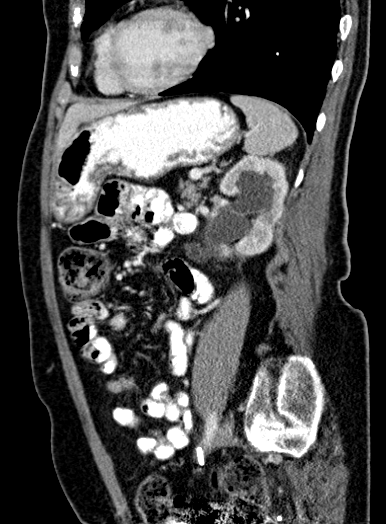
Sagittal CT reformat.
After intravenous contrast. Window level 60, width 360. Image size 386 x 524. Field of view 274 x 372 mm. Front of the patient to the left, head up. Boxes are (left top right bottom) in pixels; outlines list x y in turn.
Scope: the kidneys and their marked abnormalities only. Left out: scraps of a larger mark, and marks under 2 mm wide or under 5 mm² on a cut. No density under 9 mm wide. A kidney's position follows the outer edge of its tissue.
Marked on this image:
Left kidney (218 153 290 257).
The left kidney shows no marked focal abnormality here.